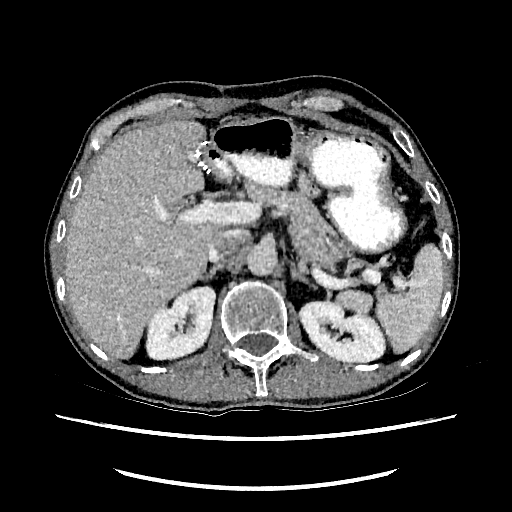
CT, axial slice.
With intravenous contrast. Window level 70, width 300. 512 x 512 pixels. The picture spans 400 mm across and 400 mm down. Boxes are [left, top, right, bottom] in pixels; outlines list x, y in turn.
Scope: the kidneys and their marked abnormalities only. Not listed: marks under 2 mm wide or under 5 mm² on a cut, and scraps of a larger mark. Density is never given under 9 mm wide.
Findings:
Right kidney tissue: [144, 285, 218, 363], cut through its upper third. Left kidney tissue: [298, 300, 387, 365].
No lesion is recorded in either kidney on this cut.